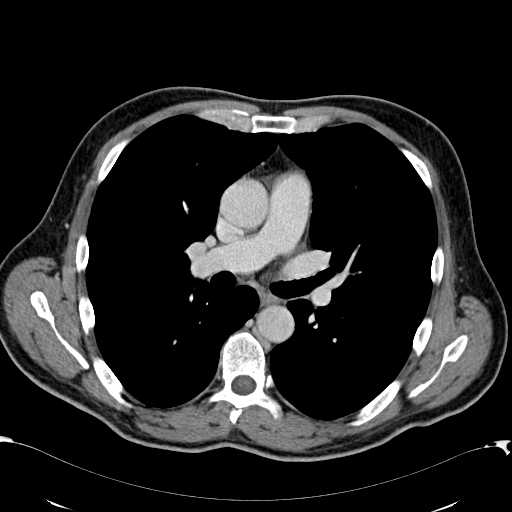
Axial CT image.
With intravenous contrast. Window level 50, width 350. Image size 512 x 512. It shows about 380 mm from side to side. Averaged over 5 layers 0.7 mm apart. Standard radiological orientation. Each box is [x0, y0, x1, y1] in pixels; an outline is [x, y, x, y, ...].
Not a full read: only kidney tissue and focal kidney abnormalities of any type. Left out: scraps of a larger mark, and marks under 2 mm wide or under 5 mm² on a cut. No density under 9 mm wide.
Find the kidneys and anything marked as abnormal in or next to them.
The slice lies above the level of the kidneys, by about 13 cm; no kidney tissue is cut.